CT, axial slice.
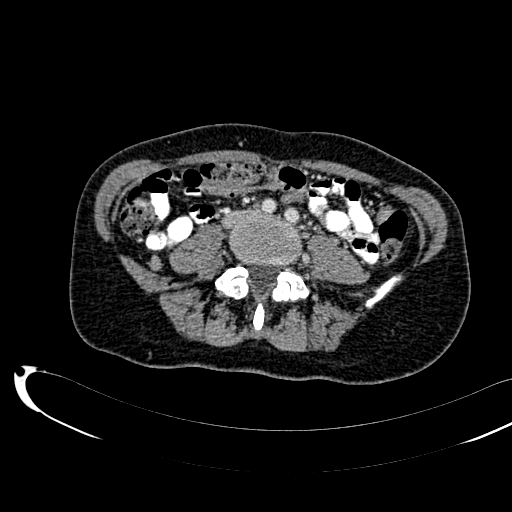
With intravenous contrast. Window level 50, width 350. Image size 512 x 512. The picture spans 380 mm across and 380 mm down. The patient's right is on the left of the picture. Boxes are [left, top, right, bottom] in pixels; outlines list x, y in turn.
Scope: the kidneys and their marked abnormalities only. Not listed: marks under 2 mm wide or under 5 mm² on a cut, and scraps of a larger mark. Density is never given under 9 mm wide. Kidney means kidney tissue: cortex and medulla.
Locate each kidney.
No kidney is on this slice, which lies about 4 cm below the level of the kidneys.
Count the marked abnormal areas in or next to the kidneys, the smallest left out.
None.